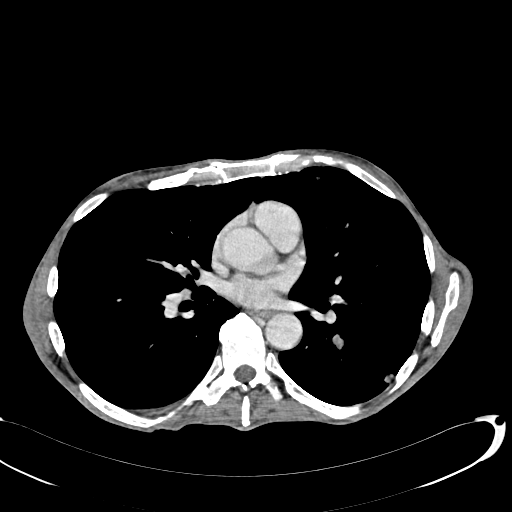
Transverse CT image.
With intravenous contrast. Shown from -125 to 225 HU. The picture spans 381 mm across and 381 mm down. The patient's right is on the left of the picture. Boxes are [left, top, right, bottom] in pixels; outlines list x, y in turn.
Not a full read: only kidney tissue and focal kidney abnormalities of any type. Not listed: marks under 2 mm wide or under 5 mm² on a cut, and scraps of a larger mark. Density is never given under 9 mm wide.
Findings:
This slice is roughly 18 cm above the level of the kidney and shows no kidney.